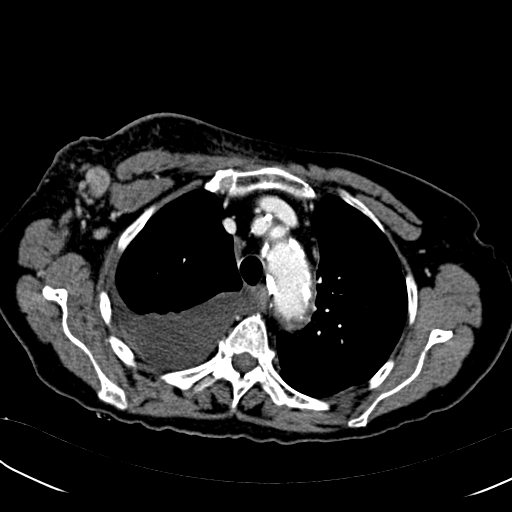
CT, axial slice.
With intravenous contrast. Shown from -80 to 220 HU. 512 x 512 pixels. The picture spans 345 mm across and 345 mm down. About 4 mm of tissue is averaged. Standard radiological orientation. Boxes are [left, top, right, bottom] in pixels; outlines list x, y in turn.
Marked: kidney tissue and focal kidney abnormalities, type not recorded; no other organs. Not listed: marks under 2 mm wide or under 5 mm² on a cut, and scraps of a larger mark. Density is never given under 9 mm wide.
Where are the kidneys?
This slice is about 19 cm above the level of the kidney and shows no kidney.
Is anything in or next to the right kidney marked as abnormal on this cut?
No.
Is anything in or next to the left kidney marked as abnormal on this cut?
No.